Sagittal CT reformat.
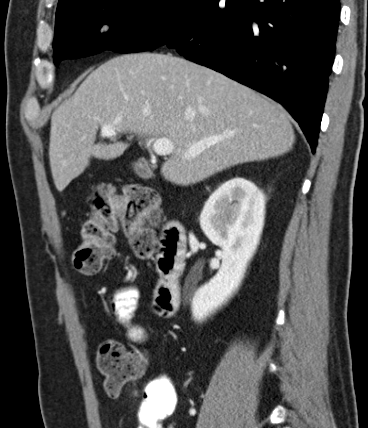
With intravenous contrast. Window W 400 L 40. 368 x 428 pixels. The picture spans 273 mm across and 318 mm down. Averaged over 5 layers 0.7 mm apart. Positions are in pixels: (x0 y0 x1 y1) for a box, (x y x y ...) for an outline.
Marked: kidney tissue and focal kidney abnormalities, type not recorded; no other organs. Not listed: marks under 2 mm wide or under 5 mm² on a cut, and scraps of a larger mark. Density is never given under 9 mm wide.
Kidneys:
The right renal parenchyma is at (190 175 267 323).
The right kidney shows no marked abnormality here.